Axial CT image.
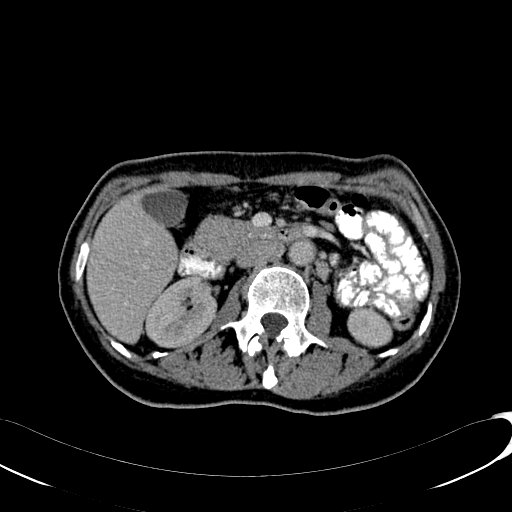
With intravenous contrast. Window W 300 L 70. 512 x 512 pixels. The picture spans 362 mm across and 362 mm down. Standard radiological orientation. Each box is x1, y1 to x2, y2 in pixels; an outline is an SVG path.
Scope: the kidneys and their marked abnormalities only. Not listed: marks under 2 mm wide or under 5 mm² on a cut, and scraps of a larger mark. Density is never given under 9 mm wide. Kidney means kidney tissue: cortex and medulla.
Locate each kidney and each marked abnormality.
Right kidney x1=144 y1=274 x2=219 y2=349. Left kidney tissue: x1=345 y1=306 x2=394 y2=350; the slice crosses its lower third.
No focal abnormality is marked in either kidney on this image.